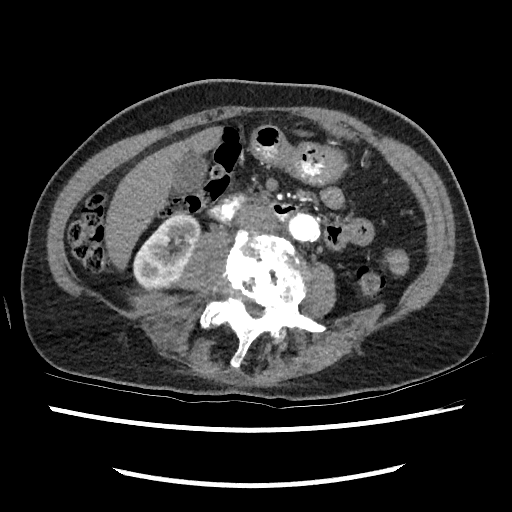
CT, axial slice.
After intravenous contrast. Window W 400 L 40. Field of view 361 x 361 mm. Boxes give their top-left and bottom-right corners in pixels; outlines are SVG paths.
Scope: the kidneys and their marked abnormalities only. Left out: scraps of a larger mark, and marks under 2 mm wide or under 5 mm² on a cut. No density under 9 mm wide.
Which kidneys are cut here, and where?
The right renal parenchyma is at x1=131 y1=213 x2=202 y2=290. The left kidney is not seen on this cut.
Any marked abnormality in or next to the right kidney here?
No. No focal abnormality is marked in the right kidney on this image.
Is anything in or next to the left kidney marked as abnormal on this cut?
No.